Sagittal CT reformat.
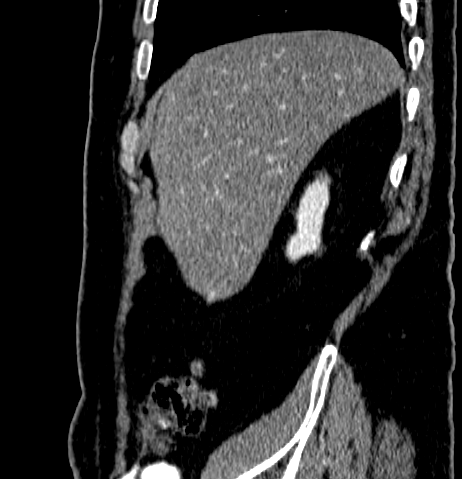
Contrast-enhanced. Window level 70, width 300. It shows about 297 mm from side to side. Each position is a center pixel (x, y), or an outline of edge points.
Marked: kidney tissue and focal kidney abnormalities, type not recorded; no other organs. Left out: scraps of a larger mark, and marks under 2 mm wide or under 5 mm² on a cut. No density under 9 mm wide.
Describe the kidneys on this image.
Right kidney tissue: outline (319, 182) (323, 182) (326, 185) (325, 190) (328, 204) (325, 209) (325, 212) (322, 215) (322, 226) (319, 234) (321, 242) (314, 250) (312, 250) (303, 257) (292, 257) (286, 249) (293, 238) (293, 235) (298, 232) (295, 227) (298, 223) (297, 215) (299, 213) (298, 211) (300, 208) (300, 201) (305, 191) (310, 187) (310, 185) (317, 184).
No focal abnormality is marked in the right kidney on this image.